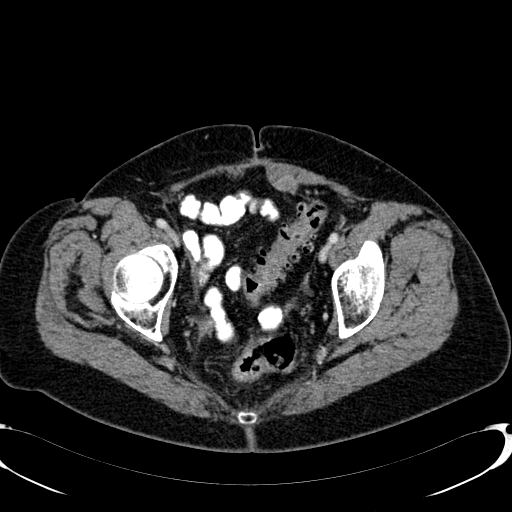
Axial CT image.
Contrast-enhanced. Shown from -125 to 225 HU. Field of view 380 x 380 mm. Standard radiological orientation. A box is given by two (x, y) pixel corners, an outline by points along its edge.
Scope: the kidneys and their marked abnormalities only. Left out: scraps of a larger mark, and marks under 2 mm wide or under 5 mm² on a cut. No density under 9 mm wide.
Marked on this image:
This slice is roughly 13 cm below the level of the kidneys and shows no kidney.